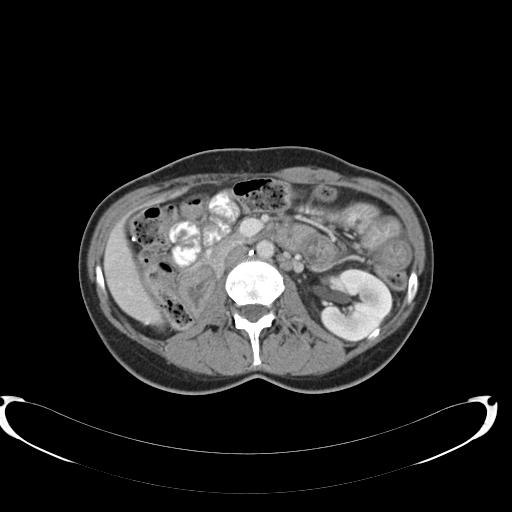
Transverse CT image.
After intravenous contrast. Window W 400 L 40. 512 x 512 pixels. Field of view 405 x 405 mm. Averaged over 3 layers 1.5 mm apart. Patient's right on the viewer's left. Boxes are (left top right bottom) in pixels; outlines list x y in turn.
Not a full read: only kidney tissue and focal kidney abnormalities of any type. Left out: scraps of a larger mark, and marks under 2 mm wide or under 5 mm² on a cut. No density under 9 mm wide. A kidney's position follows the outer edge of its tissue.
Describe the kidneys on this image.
The right kidney is absent. Left kidney tissue: (319 268 394 342); the slice crosses its mid portion.